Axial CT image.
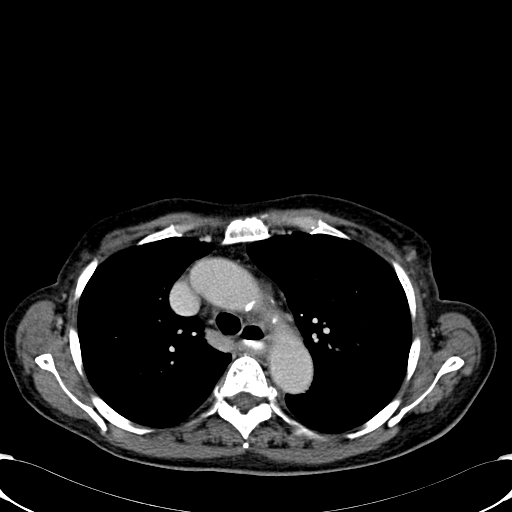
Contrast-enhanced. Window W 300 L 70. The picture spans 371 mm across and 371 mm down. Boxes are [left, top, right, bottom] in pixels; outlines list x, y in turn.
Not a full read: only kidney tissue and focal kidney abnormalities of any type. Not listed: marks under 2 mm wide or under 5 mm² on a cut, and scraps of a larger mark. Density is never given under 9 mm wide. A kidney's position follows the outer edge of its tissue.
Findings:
The slice lies above the level of the kidneys, by about 21 cm; no kidney tissue is cut.